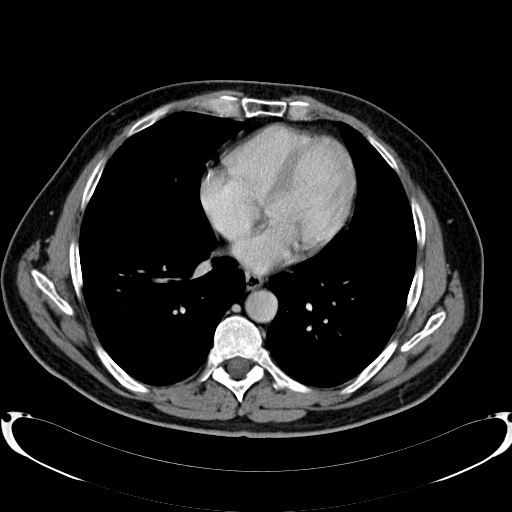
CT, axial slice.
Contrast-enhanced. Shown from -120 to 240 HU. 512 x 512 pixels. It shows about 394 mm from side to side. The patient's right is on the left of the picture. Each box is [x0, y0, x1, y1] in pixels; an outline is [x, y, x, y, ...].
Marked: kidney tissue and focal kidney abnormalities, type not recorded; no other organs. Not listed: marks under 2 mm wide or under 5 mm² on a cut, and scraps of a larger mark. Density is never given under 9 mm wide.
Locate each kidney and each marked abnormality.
No kidney is on this slice, which lies about 10 cm above the level of the kidneys.